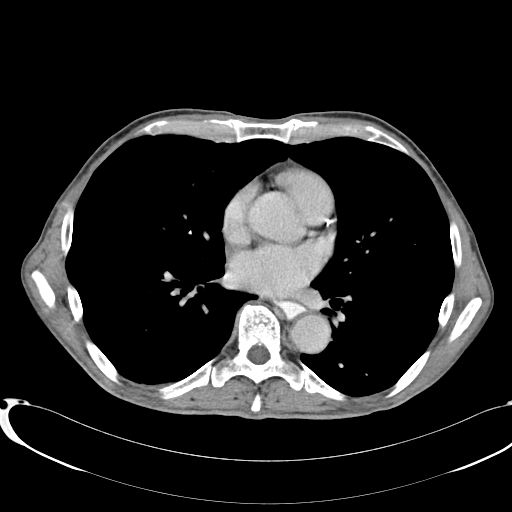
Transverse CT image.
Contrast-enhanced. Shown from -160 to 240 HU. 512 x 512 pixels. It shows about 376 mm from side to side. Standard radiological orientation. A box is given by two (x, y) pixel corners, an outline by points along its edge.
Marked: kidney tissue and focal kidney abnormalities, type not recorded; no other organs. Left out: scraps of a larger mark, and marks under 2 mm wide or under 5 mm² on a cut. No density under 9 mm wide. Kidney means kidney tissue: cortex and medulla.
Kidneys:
This slice is about 10 cm above the level of the kidneys and shows no kidney.